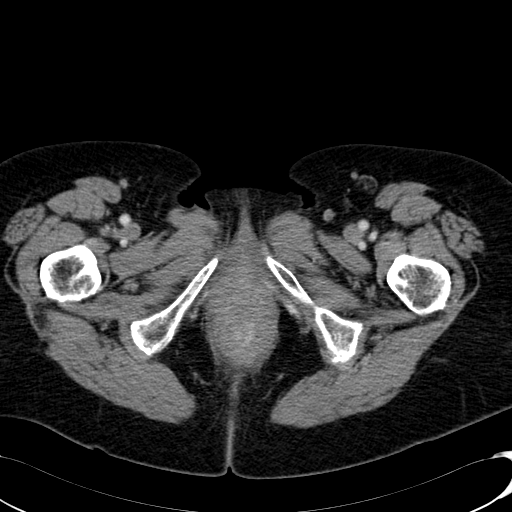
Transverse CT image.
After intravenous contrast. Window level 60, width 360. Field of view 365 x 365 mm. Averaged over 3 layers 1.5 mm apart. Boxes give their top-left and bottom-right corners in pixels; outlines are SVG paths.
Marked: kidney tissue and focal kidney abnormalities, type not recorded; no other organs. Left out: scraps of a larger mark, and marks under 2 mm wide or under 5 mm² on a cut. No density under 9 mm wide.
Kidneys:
This slice is about 18 cm below the level of the kidneys and shows no kidney.